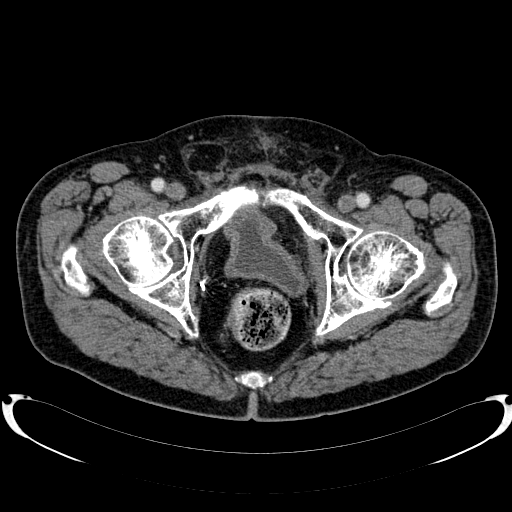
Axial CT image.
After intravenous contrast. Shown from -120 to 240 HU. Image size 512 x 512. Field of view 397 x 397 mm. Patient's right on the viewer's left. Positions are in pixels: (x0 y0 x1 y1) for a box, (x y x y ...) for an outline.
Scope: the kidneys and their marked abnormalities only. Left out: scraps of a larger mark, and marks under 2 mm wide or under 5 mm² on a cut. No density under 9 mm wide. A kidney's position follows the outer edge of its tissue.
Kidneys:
The slice lies below the level of the kidneys, by about 17 cm; no kidney tissue is cut.